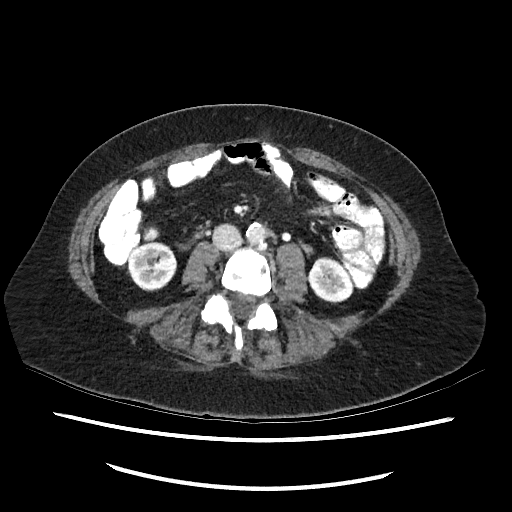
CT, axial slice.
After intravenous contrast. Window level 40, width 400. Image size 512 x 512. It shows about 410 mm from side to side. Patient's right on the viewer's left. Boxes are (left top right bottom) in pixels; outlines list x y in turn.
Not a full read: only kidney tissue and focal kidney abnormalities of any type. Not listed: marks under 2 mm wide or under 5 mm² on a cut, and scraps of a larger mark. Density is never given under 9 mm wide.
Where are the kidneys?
Right kidney tissue: outline (149 243 160 243 166 246 172 252 176 262 175 271 172 278 163 287 153 290 146 290 139 287 136 284 131 274 131 271 128 270 128 259 133 251); the slice crosses its lower pole. Left kidney tissue: outline (319 259 329 259 336 262 348 275 352 285 352 292 349 297 343 301 327 301 316 294 310 285 309 275 310 272 313 270 315 263), cut through its lower pole.
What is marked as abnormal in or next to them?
- Focal abnormality of the right kidney, at (126 269 132 275); only its edge is cut here.
No focal abnormality is marked in the left kidney on this image.